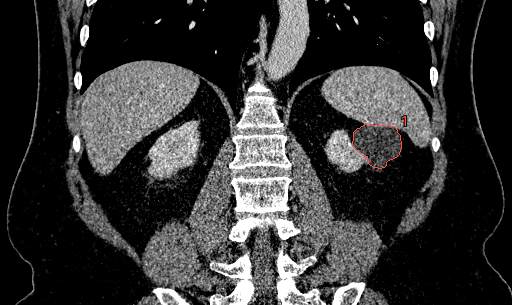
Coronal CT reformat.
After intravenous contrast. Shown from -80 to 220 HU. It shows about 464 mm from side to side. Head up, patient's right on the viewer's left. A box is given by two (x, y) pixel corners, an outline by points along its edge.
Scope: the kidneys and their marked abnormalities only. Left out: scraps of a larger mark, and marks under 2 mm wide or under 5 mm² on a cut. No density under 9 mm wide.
Right kidney tissue: outline (193, 120) (199, 122) (199, 137) (203, 146) (198, 152) (197, 157) (195, 159) (195, 163) (184, 168) (179, 175) (174, 175) (172, 181) (160, 181) (158, 177) (155, 177) (148, 170) (148, 152) (154, 142) (163, 134) (174, 128) (181, 126) (187, 121). Left kidney tissue: outline (336, 130) (346, 131) (349, 134) (350, 140) (354, 146) (367, 158) (367, 161) (353, 174) (344, 171) (335, 162) (328, 158) (326, 151) (327, 141).
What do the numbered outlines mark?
1. The left kidney has an abnormality of 43 x 39 mm, lateral part, attenuation near 0 HU, darker than the nearby kidney tissue (about 105 HU).